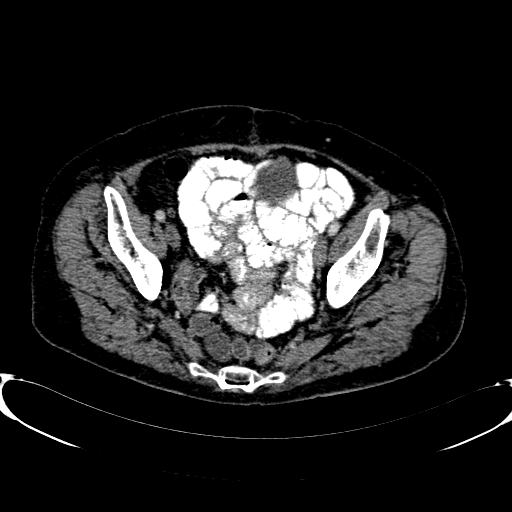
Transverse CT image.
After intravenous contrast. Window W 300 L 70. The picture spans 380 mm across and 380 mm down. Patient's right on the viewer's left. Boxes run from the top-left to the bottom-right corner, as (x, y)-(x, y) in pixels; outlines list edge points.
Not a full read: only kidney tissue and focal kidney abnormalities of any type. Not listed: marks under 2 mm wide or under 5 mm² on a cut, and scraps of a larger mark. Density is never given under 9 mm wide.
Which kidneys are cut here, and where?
No kidney is on this slice, which lies roughly 8 cm below the level of the kidney.
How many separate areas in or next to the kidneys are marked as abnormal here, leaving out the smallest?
None.